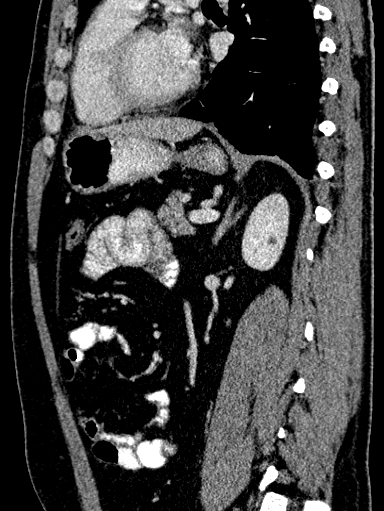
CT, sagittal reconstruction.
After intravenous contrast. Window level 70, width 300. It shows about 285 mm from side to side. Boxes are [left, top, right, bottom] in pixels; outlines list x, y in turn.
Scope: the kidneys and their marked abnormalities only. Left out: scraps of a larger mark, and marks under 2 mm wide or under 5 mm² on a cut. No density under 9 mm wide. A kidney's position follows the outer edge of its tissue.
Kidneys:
Left kidney [240, 191, 291, 272].
0.7 x 0.6 cm focal lesion of the left kidney, at [267, 236, 277, 246].